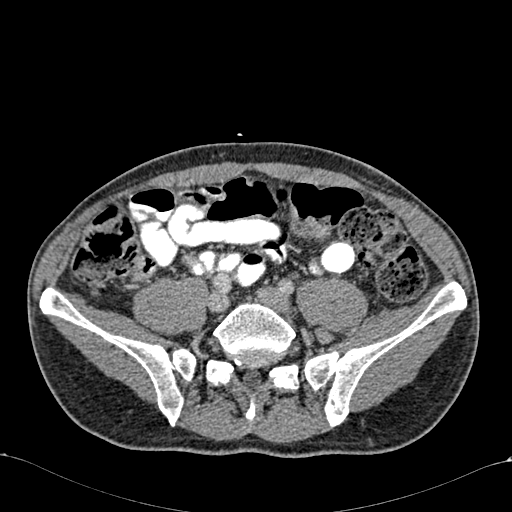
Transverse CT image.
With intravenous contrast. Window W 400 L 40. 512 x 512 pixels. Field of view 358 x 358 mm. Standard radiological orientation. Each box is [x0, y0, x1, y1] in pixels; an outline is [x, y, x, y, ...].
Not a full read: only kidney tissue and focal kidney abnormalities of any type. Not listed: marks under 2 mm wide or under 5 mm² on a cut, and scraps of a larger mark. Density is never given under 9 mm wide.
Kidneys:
This slice is roughly 5 cm below the level of the kidney and shows no kidney.